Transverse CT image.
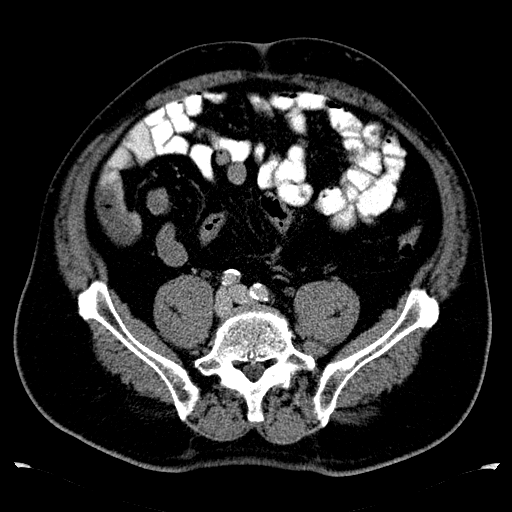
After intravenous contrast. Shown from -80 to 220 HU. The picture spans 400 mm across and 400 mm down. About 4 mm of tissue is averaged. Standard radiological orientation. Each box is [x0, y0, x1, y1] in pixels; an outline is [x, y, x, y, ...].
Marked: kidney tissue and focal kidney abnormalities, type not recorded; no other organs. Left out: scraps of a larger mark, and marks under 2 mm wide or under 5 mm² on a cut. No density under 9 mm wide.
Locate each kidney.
This slice is roughly 5 cm below the level of the kidneys and shows no kidney.
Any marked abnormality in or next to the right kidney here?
No.
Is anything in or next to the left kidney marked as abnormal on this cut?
No.